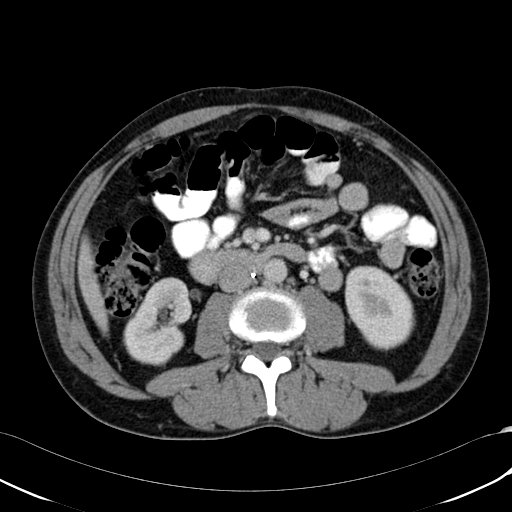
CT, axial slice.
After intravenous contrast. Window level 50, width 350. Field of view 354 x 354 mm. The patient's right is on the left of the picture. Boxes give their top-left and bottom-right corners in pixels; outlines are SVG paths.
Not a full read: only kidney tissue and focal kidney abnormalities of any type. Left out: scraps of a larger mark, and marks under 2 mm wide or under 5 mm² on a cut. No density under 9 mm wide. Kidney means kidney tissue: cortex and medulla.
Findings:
Right kidney tissue: x1=122 y1=276 x2=194 y2=366. Left kidney tissue: x1=343 y1=265 x2=414 y2=350, at the level of its lower pole.
No focal abnormality is marked in the left kidney on this image.